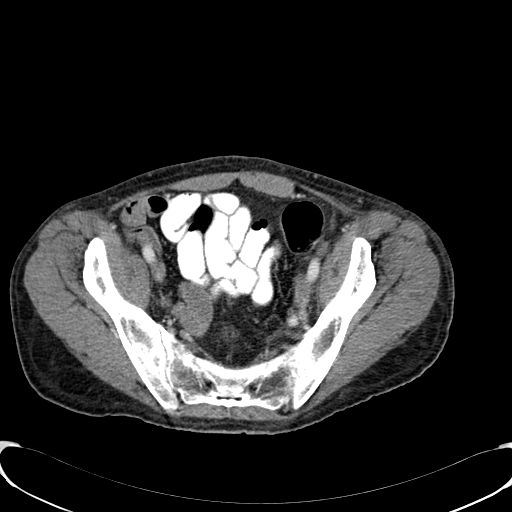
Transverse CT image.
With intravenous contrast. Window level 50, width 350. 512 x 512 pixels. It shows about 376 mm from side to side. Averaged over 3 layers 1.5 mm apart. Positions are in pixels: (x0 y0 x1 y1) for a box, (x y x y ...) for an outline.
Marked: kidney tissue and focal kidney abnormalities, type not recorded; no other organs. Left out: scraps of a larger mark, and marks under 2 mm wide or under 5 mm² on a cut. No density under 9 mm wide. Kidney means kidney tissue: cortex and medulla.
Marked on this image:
The slice lies below the level of the kidneys, by about 11 cm; no kidney tissue is cut.